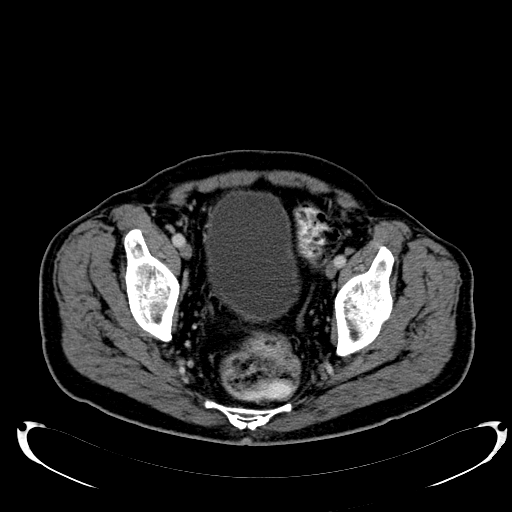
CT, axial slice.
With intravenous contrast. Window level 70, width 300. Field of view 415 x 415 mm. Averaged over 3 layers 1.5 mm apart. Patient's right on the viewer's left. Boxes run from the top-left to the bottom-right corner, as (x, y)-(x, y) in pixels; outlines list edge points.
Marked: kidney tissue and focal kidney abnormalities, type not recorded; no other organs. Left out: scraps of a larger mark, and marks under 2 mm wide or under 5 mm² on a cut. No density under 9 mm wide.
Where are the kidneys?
No kidney is on this slice, which lies roughly 13 cm below the level of the kidneys.
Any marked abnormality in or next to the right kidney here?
No.
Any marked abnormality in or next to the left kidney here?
No.